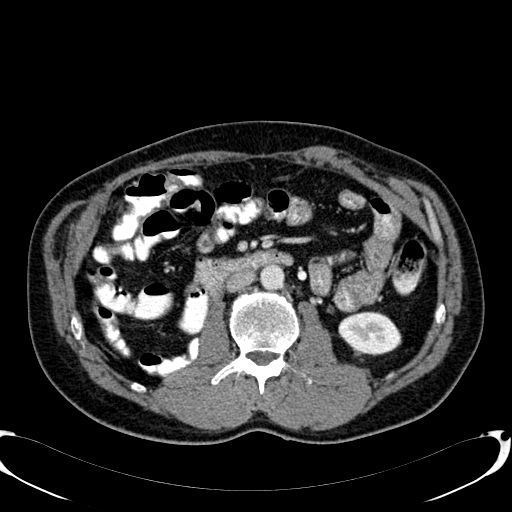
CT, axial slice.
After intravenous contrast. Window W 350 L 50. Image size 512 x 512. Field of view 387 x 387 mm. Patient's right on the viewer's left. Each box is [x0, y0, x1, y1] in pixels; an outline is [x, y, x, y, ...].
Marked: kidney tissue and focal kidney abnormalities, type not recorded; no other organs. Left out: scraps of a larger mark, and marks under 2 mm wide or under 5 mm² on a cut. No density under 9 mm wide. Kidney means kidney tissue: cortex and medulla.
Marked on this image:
No right kidney on this image. Left kidney tissue: outline [365, 312, 376, 312, 377, 314, 384, 315, 396, 325, 401, 335, 400, 344, 396, 348, 392, 351, 385, 353, 357, 352, 351, 345, 349, 345, 343, 339, 339, 331, 341, 321, 348, 318, 349, 316, 364, 314]; the slice crosses its lower pole.